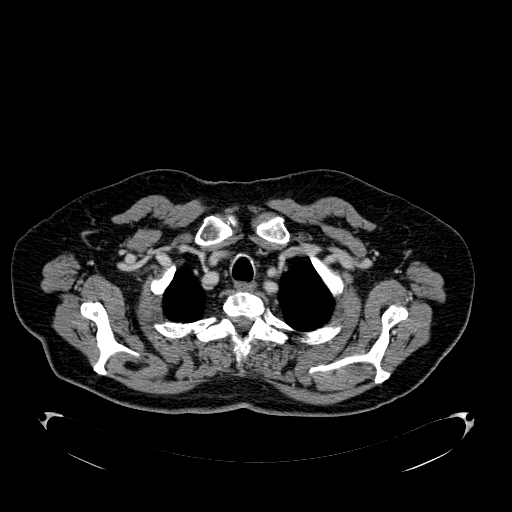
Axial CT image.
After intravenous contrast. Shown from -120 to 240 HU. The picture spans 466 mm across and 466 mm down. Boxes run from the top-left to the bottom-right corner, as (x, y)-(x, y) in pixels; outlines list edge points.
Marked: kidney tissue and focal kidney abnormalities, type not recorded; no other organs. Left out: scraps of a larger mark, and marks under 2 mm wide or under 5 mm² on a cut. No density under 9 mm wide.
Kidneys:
This slice is about 28 cm above the level of the kidneys and shows no kidney.